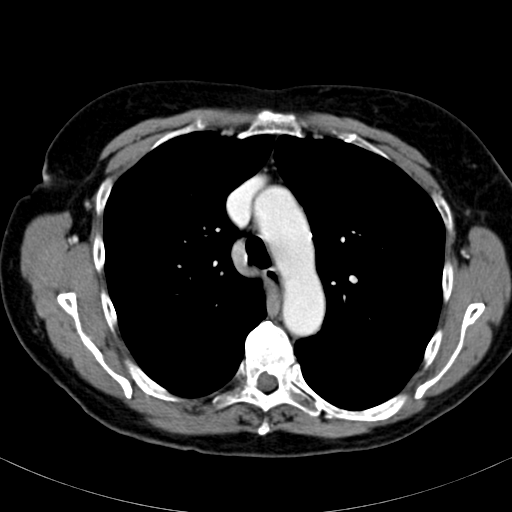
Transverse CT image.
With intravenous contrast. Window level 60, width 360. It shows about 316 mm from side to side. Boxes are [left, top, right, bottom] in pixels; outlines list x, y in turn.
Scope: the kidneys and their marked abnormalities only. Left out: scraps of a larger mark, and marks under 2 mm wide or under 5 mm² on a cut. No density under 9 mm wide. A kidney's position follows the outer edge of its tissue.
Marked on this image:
This slice is roughly 12 cm above the level of the kidneys and shows no kidney.